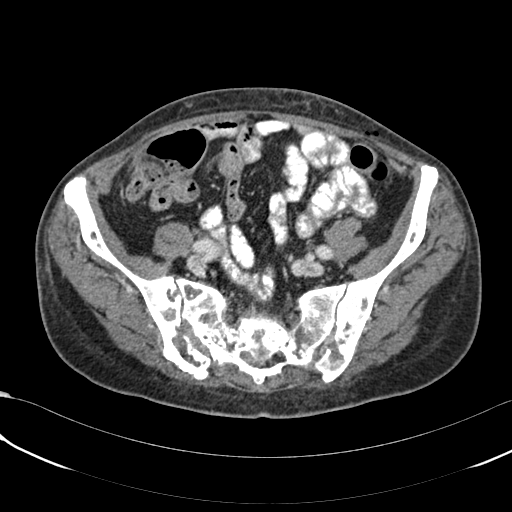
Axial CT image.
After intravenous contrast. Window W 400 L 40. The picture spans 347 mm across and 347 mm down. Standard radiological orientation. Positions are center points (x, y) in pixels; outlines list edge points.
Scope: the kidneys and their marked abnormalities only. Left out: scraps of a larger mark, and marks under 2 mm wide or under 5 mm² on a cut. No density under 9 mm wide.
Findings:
This slice is about 6 cm below the level of the kidneys and shows no kidney.